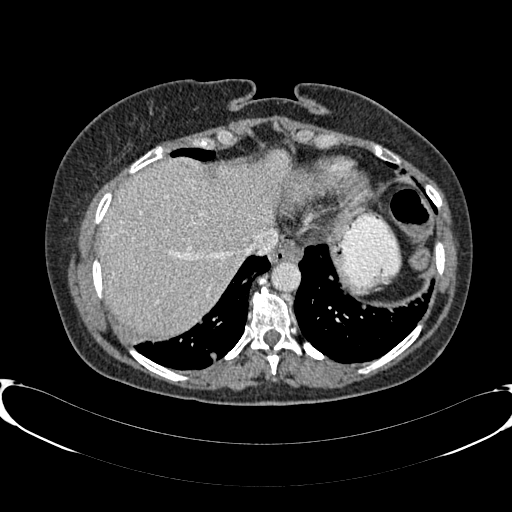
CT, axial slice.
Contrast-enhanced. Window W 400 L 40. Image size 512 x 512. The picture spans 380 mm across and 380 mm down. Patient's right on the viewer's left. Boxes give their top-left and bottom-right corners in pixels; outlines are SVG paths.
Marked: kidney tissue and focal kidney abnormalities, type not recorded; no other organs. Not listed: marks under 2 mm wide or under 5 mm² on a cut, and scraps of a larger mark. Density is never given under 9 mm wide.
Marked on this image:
The slice lies above the level of the kidneys, by roughly 4 cm; no kidney tissue is cut.